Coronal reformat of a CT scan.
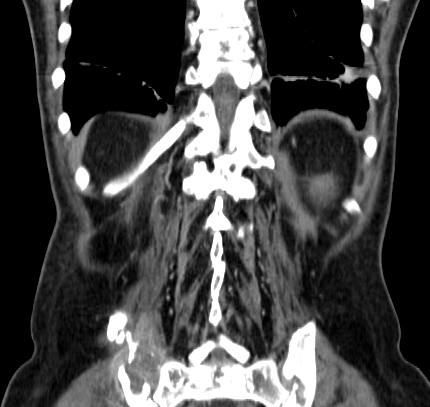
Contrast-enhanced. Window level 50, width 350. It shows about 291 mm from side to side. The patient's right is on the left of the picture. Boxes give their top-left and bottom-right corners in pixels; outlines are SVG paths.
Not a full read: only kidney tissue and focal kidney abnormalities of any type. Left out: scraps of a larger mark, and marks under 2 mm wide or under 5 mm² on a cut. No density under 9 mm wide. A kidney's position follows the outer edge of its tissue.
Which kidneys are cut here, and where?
No right kidney on this image. No left kidney tissue is outlined on this cut, only the focal lesion.
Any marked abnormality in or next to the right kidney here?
No.
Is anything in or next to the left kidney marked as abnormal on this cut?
Yes. 18 x 17 mm focal lesion of the left kidney, at x1=307 y1=175 x2=335 y2=200.